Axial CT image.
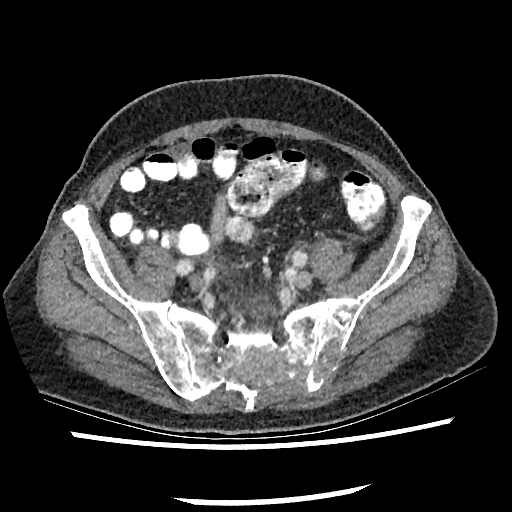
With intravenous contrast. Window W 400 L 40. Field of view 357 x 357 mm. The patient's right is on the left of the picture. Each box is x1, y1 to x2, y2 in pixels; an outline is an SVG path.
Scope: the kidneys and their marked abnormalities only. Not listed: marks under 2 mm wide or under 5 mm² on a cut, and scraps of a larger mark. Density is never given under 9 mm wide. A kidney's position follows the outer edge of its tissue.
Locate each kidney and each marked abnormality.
No kidney is on this slice, which lies about 4 cm below the level of the kidneys.